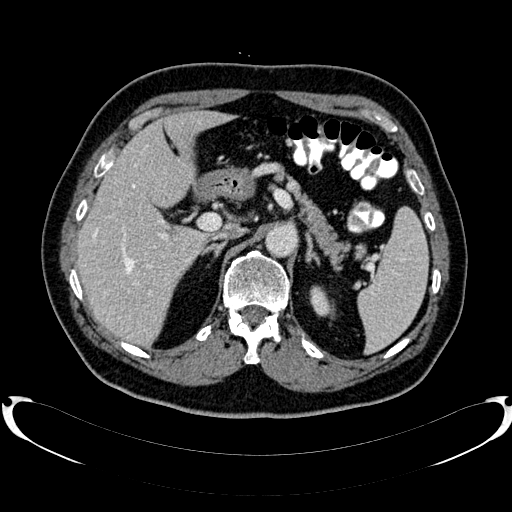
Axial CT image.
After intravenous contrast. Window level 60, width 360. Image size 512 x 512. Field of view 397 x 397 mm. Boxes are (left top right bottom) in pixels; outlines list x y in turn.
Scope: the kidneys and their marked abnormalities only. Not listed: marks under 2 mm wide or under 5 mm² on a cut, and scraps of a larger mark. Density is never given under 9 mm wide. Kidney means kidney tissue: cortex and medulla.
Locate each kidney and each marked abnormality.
This cut lies at the very end of the right kidney. Left kidney (308 284 334 318); the slice crosses its upper third.
No abnormality is recorded in the left kidney on this cut.